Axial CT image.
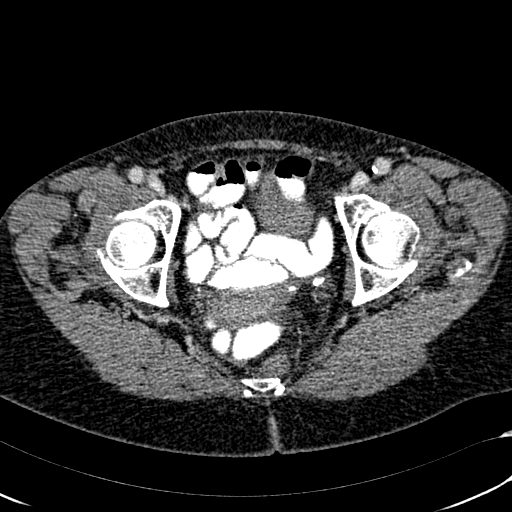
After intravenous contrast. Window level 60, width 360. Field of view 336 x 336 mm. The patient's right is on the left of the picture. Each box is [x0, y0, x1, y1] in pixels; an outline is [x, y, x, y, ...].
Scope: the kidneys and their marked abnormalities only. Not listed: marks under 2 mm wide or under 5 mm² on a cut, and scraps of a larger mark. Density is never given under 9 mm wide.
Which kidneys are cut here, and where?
This slice is about 15 cm below the level of the kidneys and shows no kidney.
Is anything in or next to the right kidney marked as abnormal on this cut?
No.
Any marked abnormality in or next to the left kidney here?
No.